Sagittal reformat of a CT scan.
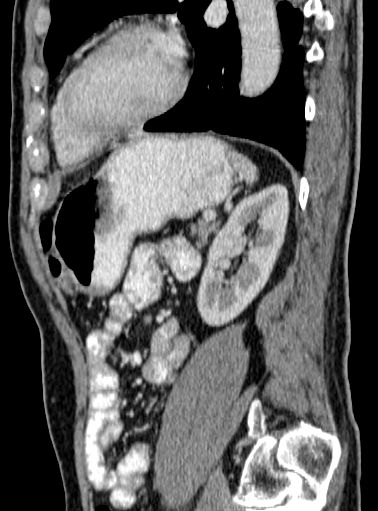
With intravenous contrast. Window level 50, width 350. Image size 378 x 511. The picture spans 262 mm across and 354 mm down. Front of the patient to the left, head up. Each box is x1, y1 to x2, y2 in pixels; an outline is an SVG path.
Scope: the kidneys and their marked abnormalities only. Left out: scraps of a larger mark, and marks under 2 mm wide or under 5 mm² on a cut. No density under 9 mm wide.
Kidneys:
Left kidney tissue: x1=196 y1=182 x2=290 y2=327.
The left kidney shows no marked focal lesion here.